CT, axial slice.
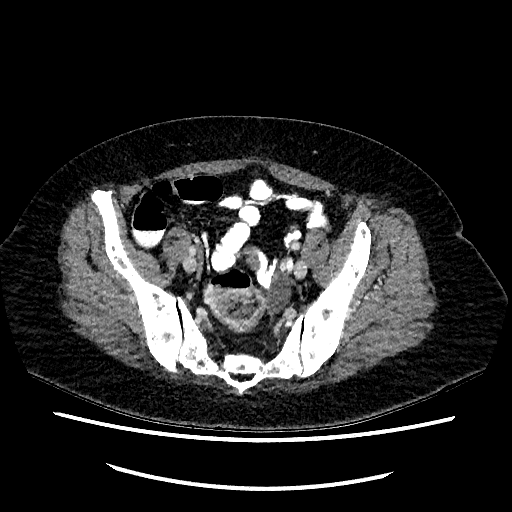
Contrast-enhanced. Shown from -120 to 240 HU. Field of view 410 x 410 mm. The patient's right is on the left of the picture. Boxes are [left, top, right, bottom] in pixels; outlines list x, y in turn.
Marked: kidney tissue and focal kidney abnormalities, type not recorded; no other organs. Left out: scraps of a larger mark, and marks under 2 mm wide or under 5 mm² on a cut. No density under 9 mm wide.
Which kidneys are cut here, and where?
The slice lies below the level of the kidneys, by roughly 6 cm; no kidney tissue is cut.
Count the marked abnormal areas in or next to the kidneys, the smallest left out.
None.